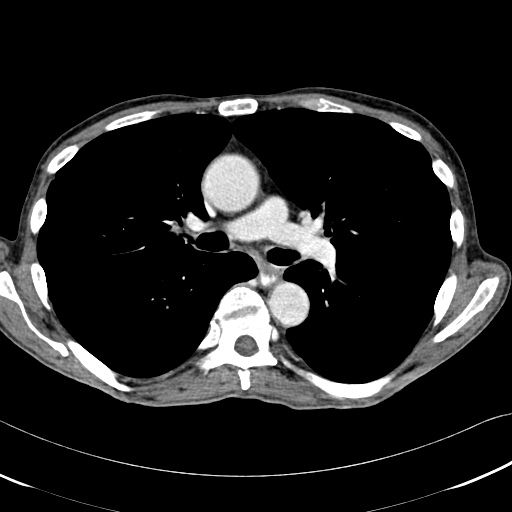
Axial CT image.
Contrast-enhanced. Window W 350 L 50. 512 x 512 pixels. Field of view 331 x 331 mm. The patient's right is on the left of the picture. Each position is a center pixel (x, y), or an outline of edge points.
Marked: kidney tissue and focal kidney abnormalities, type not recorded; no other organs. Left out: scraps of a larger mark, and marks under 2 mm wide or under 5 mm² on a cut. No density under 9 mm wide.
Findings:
The slice lies above the level of the kidneys, by about 12 cm; no kidney tissue is cut.